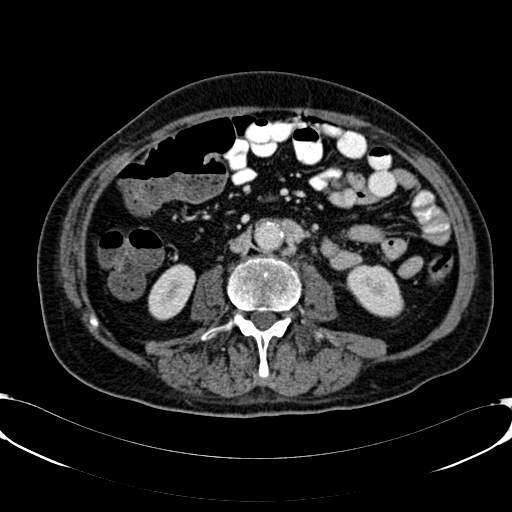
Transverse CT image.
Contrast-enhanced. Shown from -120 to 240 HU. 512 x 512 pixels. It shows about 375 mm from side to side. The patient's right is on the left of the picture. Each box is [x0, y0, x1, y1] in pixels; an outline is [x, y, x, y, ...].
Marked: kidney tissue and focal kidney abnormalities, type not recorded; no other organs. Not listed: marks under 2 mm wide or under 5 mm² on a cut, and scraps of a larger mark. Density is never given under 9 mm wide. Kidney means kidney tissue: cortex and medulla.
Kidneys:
Right kidney tissue: outline [177, 265, 187, 266, 191, 268, 194, 273, 195, 277, 192, 291, 185, 306, 178, 314, 167, 319, 157, 319, 153, 317, 149, 312, 150, 294, 158, 279, 170, 268]; the slice crosses its lower third. Left kidney tissue: outline [359, 266, 380, 266, 392, 274, 396, 281, 398, 289, 404, 299, 404, 307, 397, 317, 385, 317, 376, 315, 370, 312, 356, 298, 348, 286, 348, 276, 355, 268], cut through its lower third.
No focal abnormality is recorded in either kidney on this cut.